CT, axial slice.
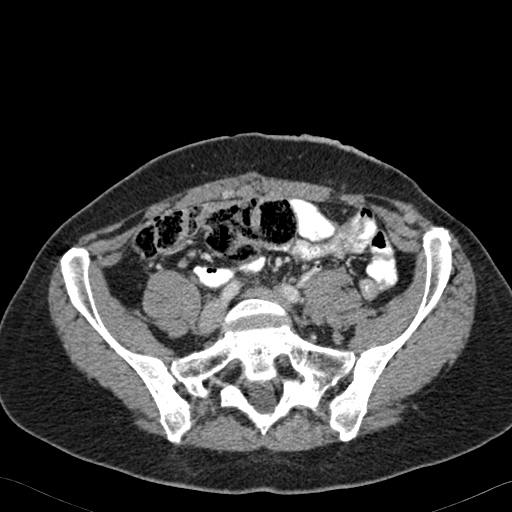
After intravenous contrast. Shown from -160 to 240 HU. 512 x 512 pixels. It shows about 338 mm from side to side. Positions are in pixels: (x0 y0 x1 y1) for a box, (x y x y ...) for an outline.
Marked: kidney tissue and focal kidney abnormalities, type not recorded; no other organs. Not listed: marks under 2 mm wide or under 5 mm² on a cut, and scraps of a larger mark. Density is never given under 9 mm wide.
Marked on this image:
No kidney is on this slice, which lies roughly 6 cm below the level of the kidneys.